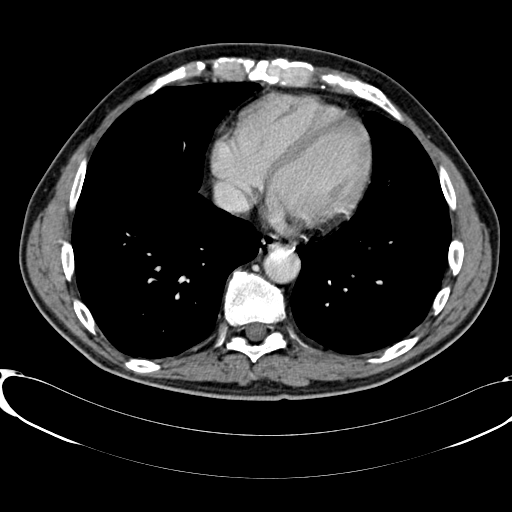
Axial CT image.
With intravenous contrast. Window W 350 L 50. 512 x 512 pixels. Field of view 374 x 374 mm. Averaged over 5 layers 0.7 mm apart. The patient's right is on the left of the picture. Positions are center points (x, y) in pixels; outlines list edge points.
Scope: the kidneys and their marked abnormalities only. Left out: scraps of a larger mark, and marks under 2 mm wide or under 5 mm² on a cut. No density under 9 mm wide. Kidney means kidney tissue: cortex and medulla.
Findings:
No kidney is on this slice, which lies about 7 cm above the level of the kidneys.